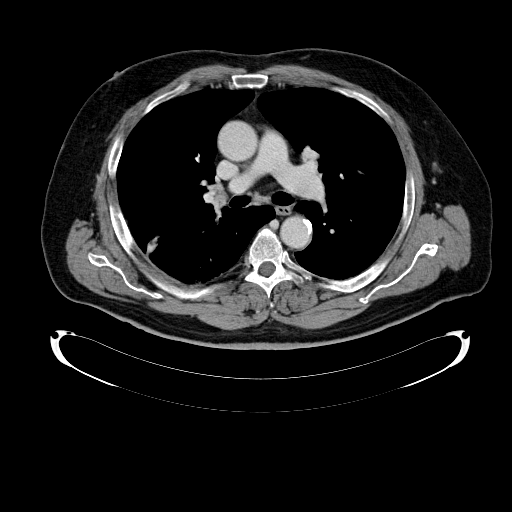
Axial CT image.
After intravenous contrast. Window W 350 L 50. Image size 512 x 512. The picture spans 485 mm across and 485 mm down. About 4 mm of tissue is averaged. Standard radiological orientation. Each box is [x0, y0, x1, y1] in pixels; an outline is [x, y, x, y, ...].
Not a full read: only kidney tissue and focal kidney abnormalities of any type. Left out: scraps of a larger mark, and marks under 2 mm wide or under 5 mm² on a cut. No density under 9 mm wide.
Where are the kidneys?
No kidney is on this slice, which lies roughly 16 cm above the level of the kidneys.
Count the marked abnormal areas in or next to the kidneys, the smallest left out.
None.